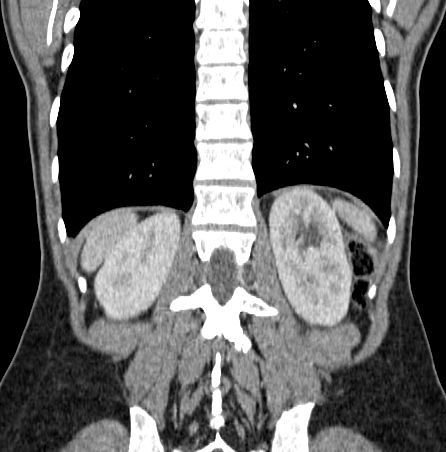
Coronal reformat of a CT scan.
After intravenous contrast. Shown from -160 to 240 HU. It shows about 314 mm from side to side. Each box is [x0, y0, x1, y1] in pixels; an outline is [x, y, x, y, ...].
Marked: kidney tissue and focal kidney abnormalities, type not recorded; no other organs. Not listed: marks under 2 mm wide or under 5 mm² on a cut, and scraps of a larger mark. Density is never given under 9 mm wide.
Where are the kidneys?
Right kidney tissue: [93, 209, 182, 320]. Left kidney tissue: [267, 186, 353, 328].
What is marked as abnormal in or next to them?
No focal abnormality is marked in either kidney on this image.